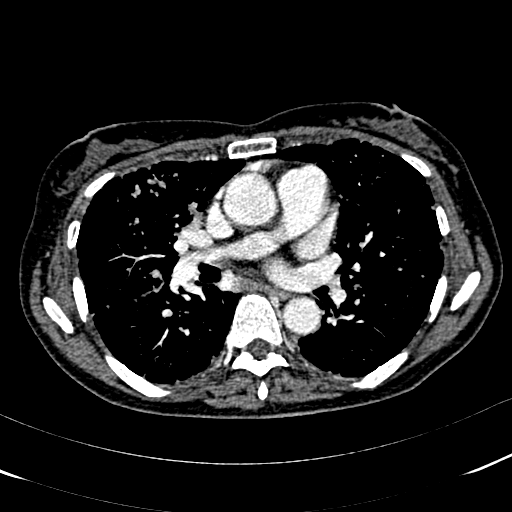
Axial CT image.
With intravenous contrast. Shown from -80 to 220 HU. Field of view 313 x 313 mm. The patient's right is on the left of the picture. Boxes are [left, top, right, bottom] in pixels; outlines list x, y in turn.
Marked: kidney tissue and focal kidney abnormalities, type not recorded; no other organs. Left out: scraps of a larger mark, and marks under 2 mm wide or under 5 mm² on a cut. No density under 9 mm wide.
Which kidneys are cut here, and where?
No kidney is on this slice, which lies roughly 11 cm above the level of the kidneys.
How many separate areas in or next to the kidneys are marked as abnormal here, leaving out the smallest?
None.